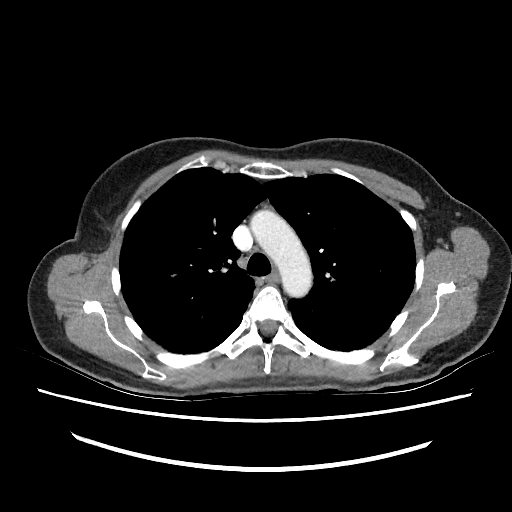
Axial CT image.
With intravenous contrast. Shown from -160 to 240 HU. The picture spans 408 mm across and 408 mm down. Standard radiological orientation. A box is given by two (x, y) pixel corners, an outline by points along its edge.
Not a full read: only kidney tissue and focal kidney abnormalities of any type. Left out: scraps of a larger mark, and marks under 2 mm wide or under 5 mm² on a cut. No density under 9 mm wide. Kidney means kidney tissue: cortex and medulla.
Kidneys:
No kidney is on this slice, which lies about 18 cm above the level of the kidneys.